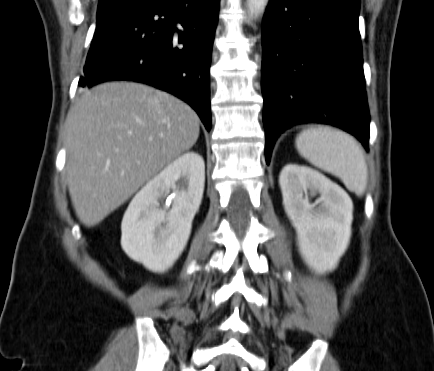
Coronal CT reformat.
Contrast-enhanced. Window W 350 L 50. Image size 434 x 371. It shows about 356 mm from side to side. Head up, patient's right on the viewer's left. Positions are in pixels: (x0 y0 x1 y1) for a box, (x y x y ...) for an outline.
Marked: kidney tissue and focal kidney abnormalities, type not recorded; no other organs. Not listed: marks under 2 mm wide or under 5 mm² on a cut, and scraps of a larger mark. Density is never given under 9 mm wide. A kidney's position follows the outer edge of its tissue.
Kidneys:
Right kidney tissue: (119 150 207 274). Left kidney tissue: (277 162 355 277).
No focal abnormality is recorded in either kidney on this cut.